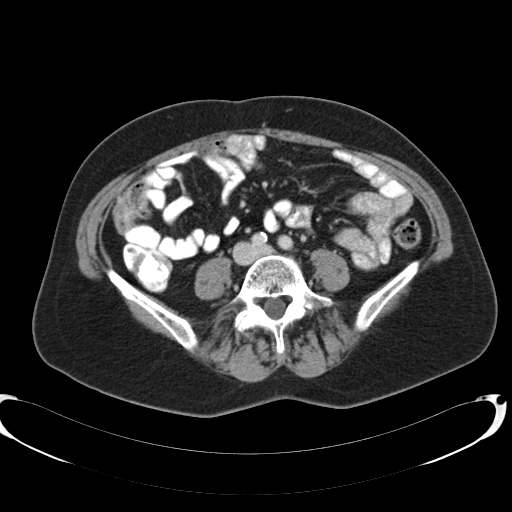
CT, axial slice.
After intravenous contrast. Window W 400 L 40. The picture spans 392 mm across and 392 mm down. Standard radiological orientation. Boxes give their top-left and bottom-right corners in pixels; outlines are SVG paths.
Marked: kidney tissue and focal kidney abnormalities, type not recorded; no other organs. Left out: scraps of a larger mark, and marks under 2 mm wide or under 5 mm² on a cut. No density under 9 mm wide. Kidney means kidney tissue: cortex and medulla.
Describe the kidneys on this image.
The slice lies below the level of the kidneys, by less than 3 cm; no kidney tissue is cut.